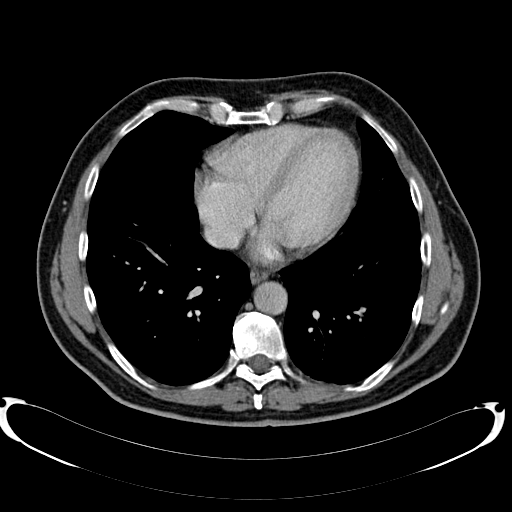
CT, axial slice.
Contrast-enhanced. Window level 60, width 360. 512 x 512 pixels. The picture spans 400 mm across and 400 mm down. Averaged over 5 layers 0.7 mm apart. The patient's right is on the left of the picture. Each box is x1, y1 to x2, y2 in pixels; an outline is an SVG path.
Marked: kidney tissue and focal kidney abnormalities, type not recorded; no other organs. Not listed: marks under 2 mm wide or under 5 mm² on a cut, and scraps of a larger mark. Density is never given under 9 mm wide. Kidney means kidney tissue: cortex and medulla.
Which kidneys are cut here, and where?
This slice is roughly 7 cm above the level of the kidneys and shows no kidney.
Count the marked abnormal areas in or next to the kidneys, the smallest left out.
None.